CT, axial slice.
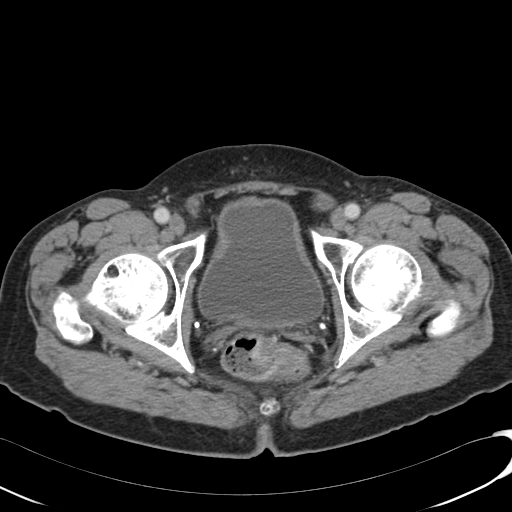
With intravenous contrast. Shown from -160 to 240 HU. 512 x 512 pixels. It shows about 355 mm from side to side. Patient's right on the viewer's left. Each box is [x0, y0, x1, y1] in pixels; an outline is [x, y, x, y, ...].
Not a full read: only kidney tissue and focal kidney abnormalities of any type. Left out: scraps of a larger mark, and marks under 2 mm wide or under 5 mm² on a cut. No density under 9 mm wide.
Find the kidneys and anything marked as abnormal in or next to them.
This slice is roughly 16 cm below the level of the kidneys and shows no kidney.